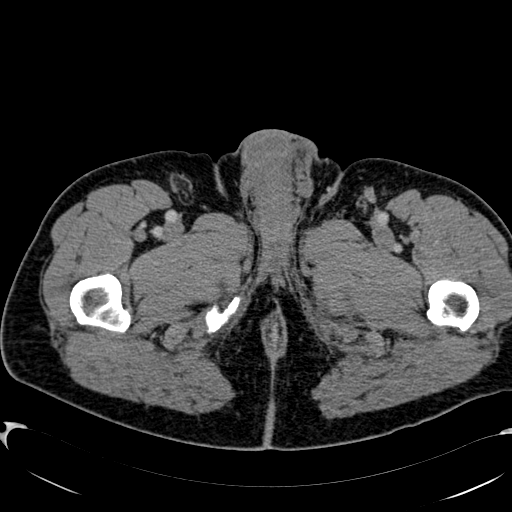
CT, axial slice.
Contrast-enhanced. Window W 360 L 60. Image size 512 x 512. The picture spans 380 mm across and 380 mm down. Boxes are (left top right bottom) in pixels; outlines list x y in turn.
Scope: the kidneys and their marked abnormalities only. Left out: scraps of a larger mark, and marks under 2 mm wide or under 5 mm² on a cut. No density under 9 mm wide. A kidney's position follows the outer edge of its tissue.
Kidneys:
This slice is about 26 cm below the level of the kidney and shows no kidney.